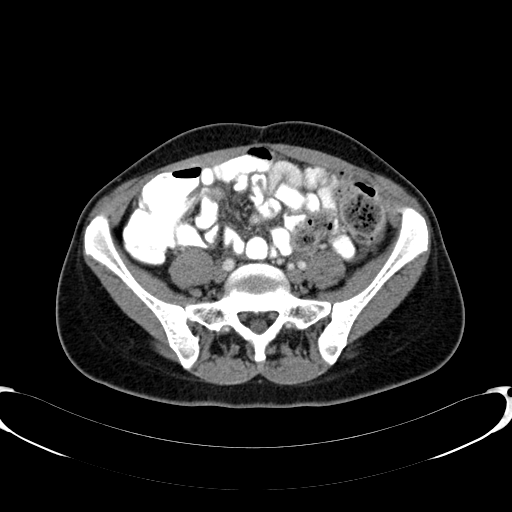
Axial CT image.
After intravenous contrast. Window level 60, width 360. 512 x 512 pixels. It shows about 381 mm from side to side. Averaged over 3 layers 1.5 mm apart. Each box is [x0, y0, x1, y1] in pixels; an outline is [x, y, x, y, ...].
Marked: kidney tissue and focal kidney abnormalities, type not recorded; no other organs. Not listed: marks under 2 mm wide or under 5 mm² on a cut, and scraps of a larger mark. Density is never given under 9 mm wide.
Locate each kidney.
This slice is roughly 5 cm below the level of the kidneys and shows no kidney.
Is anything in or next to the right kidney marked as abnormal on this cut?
No.
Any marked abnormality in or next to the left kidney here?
No.